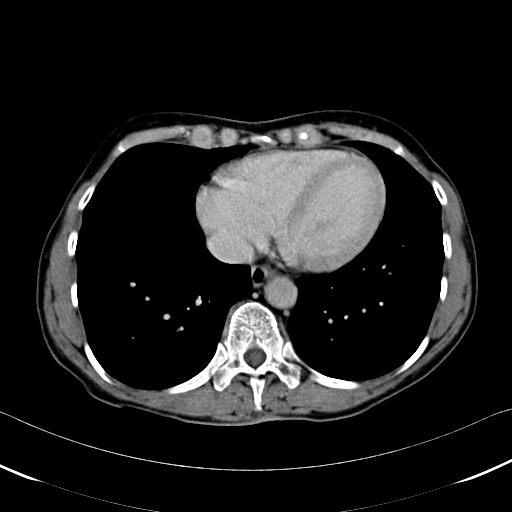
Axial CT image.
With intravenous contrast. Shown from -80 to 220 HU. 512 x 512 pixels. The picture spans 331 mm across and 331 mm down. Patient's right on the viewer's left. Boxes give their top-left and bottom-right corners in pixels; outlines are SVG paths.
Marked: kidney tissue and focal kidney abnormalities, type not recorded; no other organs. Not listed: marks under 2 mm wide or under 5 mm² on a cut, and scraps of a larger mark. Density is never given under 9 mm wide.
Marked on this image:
This slice is about 7 cm above the level of the kidneys and shows no kidney.